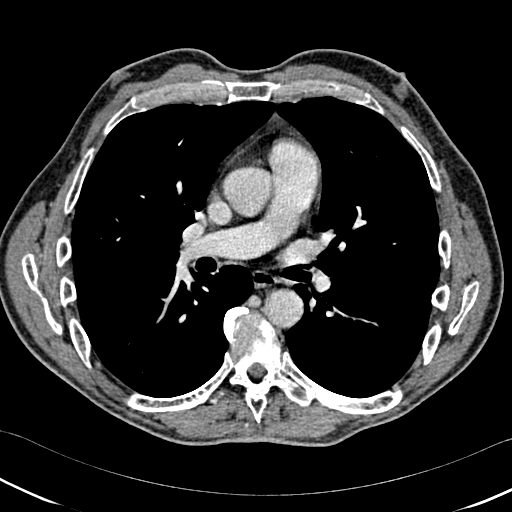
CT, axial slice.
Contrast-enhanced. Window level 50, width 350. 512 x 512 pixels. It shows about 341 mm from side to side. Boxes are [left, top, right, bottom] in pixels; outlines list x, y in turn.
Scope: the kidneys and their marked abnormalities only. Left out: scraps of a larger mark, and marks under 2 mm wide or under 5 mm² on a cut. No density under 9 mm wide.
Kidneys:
This slice is roughly 12 cm above the level of the kidneys and shows no kidney.